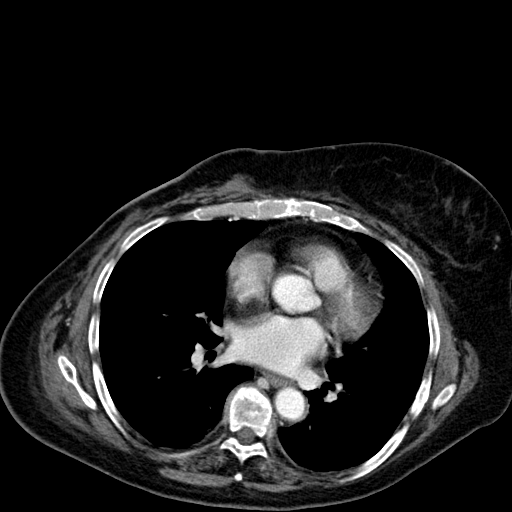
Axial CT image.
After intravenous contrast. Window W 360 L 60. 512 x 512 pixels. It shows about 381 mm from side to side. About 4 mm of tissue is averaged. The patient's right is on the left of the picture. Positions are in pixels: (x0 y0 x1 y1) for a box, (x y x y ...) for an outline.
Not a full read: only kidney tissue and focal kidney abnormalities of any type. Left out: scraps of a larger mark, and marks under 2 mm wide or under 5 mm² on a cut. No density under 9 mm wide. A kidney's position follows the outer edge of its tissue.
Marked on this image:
The slice lies above the level of the kidneys, by about 9 cm; no kidney tissue is cut.